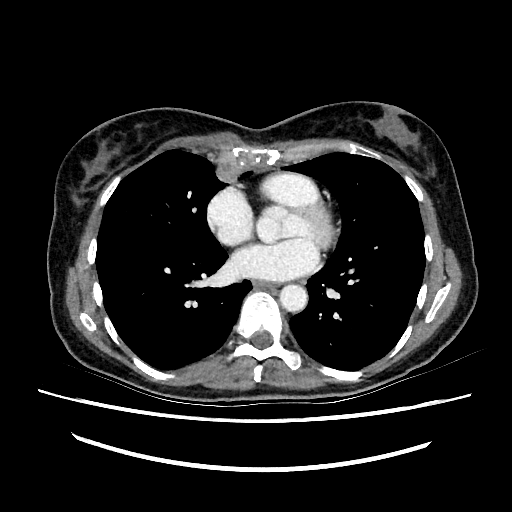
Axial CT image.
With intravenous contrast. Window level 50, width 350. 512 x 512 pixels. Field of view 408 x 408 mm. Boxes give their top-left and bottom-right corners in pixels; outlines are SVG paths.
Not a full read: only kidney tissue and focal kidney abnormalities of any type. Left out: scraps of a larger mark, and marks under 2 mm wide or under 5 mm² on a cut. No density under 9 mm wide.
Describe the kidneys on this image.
The slice lies above the level of the kidneys, by about 10 cm; no kidney tissue is cut.